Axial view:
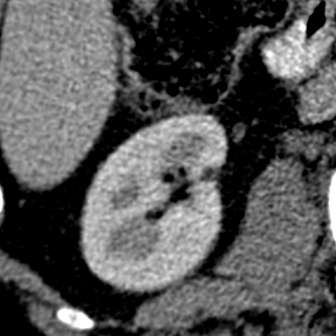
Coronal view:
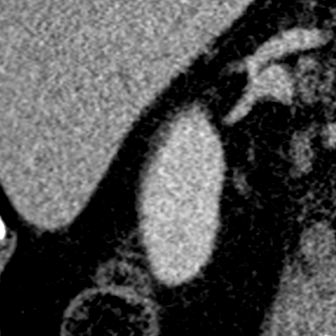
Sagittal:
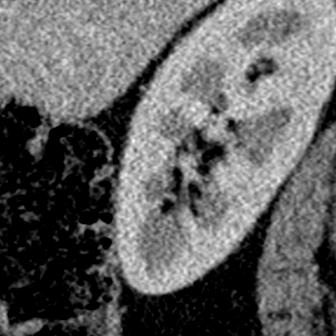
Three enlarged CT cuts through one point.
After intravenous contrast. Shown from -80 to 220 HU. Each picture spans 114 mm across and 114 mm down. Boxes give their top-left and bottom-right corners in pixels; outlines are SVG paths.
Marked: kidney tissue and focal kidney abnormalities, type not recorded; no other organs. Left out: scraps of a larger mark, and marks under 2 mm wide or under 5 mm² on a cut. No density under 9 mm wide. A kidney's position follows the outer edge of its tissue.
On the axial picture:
Right kidney x1=80 y1=111 x2=230 y2=290.
No focal lesion is recorded in the right kidney on this cut.
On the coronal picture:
Right kidney x1=135 y1=110 x2=227 y2=288.
No focal abnormality is marked in the right kidney on this image.
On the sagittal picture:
Right kidney x1=111 y1=0 x2=335 y2=300.
No focal lesion is recorded in the right kidney on this cut.